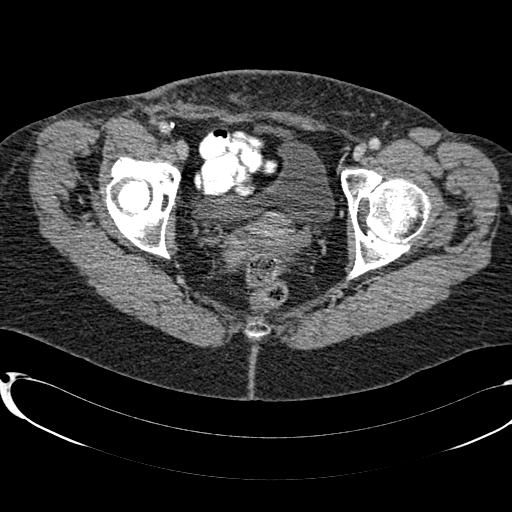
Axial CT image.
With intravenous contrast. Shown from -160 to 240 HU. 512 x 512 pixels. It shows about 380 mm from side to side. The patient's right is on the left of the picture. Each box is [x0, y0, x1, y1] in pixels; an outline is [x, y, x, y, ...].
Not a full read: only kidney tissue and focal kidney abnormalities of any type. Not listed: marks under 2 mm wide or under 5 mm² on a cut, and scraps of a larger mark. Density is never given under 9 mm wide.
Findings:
No kidney is on this slice, which lies roughly 12 cm below the level of the kidneys.